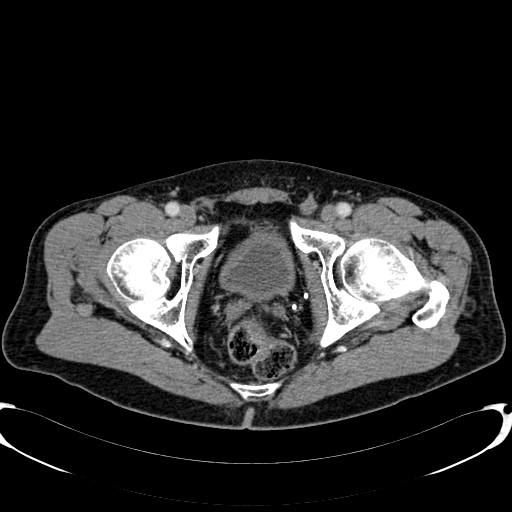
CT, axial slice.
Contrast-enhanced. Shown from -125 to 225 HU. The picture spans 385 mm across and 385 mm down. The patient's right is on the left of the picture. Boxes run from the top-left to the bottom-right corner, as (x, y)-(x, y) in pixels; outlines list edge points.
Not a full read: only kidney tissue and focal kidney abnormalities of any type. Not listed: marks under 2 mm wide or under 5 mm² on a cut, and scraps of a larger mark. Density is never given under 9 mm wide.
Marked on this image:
This slice is roughly 16 cm below the level of the kidneys and shows no kidney.